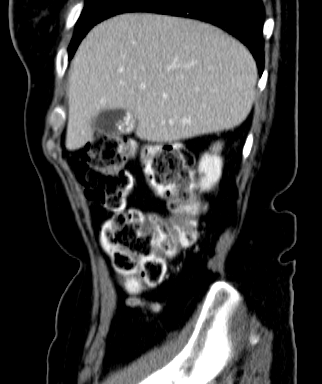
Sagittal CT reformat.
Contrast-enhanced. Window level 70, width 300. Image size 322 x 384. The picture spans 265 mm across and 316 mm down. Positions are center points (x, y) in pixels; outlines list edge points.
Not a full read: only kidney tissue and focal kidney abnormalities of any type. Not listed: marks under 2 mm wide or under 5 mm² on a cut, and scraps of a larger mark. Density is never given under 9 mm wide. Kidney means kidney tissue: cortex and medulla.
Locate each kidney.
Right kidney tissue: outline (212, 152) (216, 152) (221, 157) (222, 171) (221, 172) (221, 177) (217, 183) (210, 189) (206, 190) (201, 184) (202, 176) (199, 172) (199, 163) (201, 158) (205, 154) (210, 154).
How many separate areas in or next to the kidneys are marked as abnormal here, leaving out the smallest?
None.
No focal abnormality is marked in the right kidney on this image.